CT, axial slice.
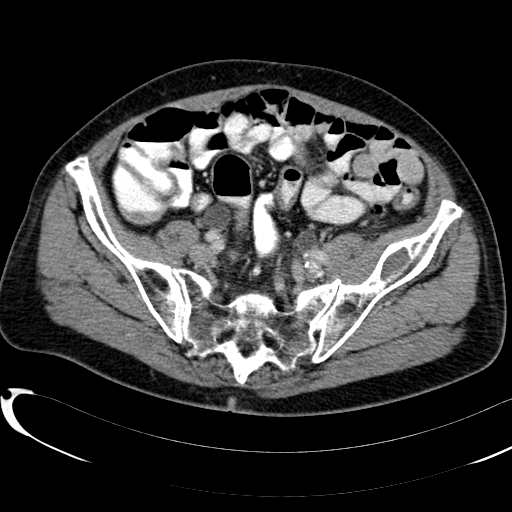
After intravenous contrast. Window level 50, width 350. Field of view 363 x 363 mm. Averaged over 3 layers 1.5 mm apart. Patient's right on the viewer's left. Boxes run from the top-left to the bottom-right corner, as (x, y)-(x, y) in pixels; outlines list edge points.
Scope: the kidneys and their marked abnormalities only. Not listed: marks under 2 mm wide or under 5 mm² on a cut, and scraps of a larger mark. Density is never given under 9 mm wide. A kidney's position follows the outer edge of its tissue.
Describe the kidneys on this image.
This slice is about 5 cm below the level of the kidneys and shows no kidney.